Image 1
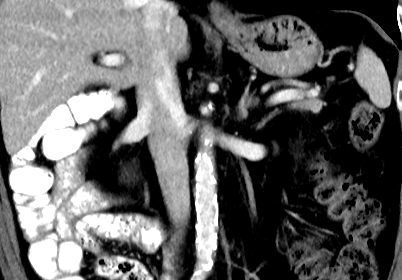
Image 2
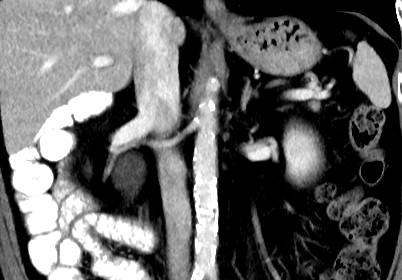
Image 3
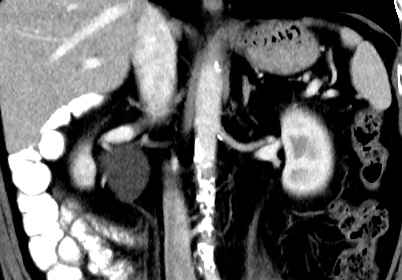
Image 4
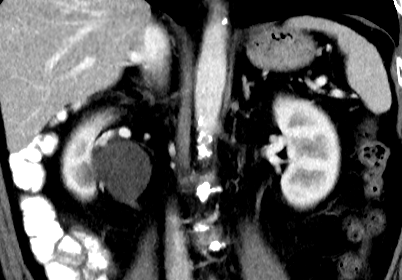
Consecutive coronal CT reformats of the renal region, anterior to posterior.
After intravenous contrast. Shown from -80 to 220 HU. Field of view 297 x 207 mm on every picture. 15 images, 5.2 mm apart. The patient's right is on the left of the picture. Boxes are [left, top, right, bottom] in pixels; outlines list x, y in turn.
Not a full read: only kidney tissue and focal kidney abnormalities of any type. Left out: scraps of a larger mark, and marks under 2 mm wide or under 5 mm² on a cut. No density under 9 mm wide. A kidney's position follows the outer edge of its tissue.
The left kidney comes into view on image 2. Right kidney: first seen on image 3. On image 3, right kidney [70, 143, 96, 190] and left kidney [279, 108, 334, 198]. No abnormality is marked on images 1 to 4.
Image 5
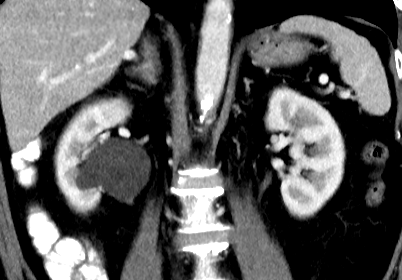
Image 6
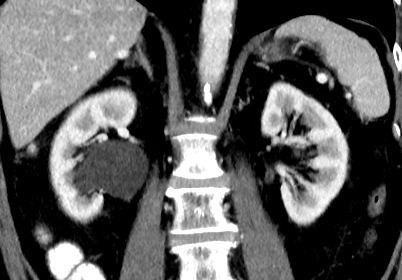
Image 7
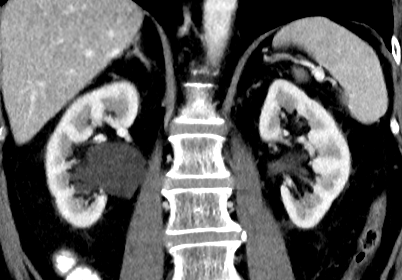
Image 7: right kidney [44, 80, 141, 231] and left kidney [257, 77, 353, 232]. No abnormality is marked on images 5 to 7.
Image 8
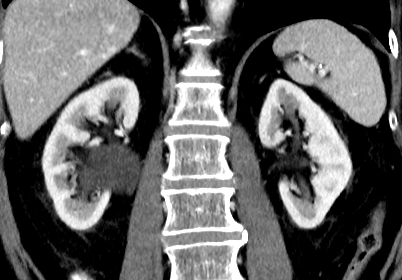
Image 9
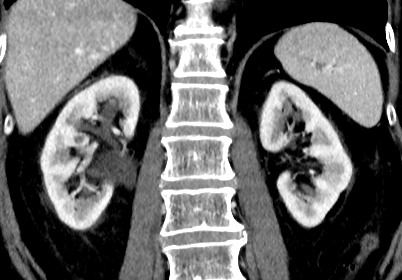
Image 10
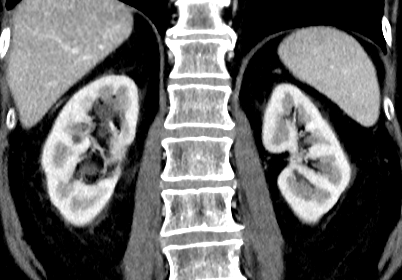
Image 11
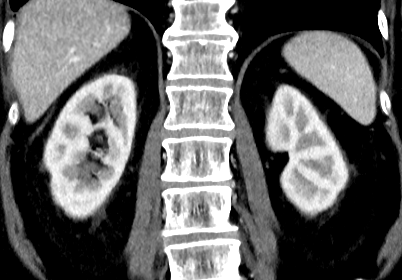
On image 11, right kidney [42, 72, 138, 220] and left kidney [264, 82, 351, 216]. Abnormality of the right kidney, middle third, 9 x 7 mm, on images 9 to 10, widest on image 10 at [71, 134, 85, 146].
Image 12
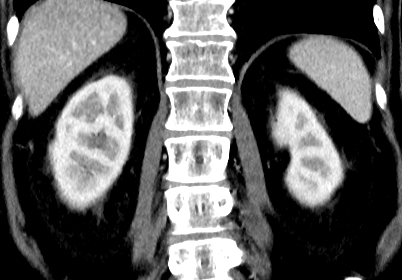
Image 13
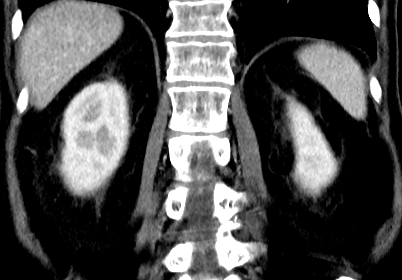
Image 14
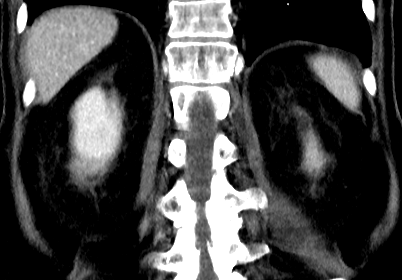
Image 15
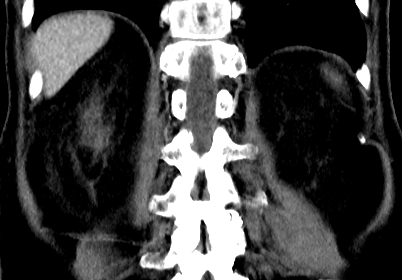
Left kidney: last seen on image 14. Right kidney: last seen on image 14.
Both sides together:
The right kidney measures about 12 cm from pole to pole (tissue volume about 180 mL), with one marked abnormality seen on these images.
The left kidney measures about 11.5 cm from pole to pole (tissue volume about 180 mL), with no marked abnormalities.